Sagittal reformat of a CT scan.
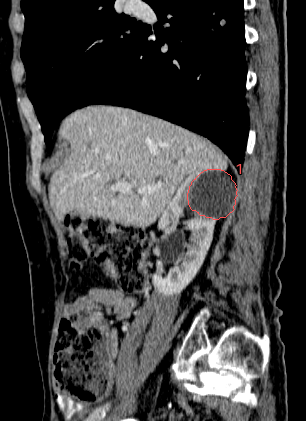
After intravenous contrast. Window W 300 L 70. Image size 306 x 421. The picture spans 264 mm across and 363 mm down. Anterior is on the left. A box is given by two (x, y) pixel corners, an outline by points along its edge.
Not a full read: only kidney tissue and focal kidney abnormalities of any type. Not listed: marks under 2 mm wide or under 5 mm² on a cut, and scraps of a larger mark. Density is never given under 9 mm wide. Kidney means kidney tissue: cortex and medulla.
Right kidney tissue: outline (201, 171) (204, 172) (197, 179) (197, 181) (193, 183) (191, 187) (189, 199) (193, 209) (200, 211) (201, 214) (218, 218) (213, 231) (212, 244) (201, 270) (192, 280) (192, 282) (180, 296) (174, 296) (172, 298) (168, 298) (164, 300) (154, 291) (154, 288) (152, 286) (153, 277) (157, 272) (163, 272) (164, 275) (166, 275) (171, 268) (181, 265) (183, 263) (183, 256) (187, 253) (191, 243) (191, 231) (189, 229) (189, 225) (194, 215) (189, 209) (185, 209) (183, 212) (183, 216) (177, 218) (177, 221) (162, 230) (159, 229) (160, 218) (182, 181) (190, 174).
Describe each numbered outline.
1. Focal lesion of the right kidney, posterior upper pole, 43 x 41 mm, average density 5 HU, close to water in density, darker than the nearby kidney tissue (about 85 HU).